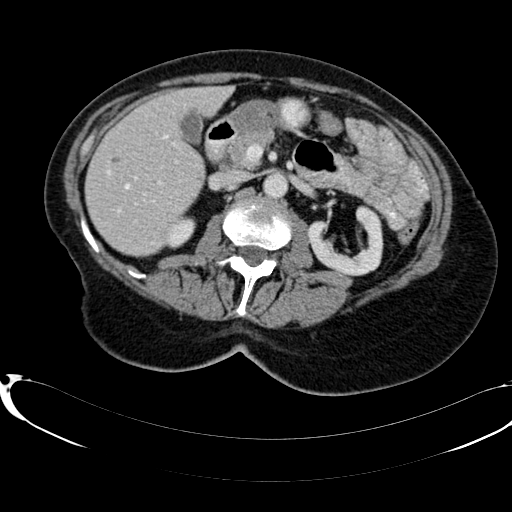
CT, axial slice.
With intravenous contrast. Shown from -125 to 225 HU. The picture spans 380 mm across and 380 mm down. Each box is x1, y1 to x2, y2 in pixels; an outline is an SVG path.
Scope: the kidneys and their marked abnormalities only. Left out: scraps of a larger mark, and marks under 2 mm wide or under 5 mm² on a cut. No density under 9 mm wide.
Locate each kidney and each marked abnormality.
Right kidney x1=165 y1=216 x2=197 y2=250; the slice crosses its upper pole. The left renal parenchyma is at x1=307 y1=205 x2=385 y2=278.
No focal abnormality is marked in either kidney on this image.